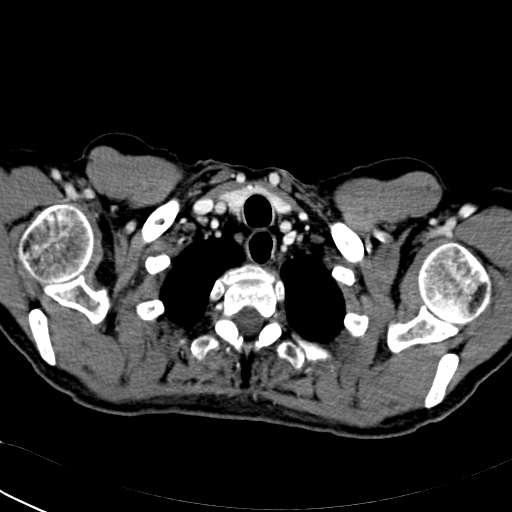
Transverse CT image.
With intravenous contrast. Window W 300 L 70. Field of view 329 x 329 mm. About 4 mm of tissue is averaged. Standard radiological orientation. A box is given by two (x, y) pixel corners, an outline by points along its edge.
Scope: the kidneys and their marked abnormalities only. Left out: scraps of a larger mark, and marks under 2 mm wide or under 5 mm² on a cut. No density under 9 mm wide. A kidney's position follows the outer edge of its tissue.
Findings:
The slice lies above the level of the kidney, by roughly 27 cm; no kidney tissue is cut.